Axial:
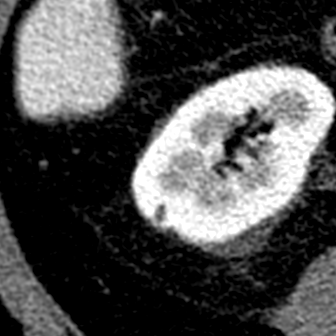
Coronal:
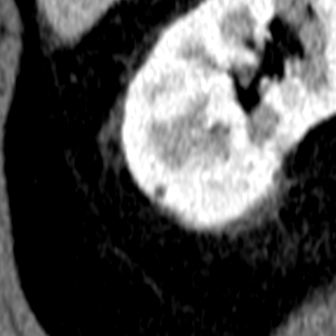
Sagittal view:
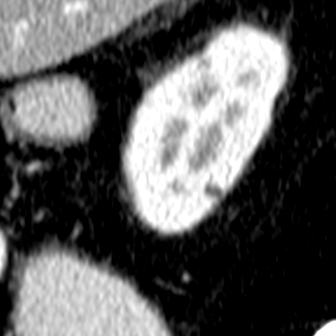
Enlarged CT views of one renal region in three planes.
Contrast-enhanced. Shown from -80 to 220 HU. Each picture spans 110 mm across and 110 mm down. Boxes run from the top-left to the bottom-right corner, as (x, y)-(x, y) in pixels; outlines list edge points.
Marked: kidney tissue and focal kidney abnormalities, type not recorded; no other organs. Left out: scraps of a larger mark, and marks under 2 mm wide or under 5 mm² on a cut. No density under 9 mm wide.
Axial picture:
Right kidney tissue: (130, 63)-(335, 254), cut through its lower pole.
8 mm focal lesion of the right kidney, posterolateral part, at (151, 201)-(168, 230).
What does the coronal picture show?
Right kidney (116, 0)-(335, 234) (cut off by the picture's edge).
Focal lesion of the right kidney, at (151, 184)-(168, 200); under 5 mm on this cut.
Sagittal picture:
Right kidney (119, 23)-(293, 238).
The right kidney has a focal lesion of 7 mm, posterior part, at (202, 181)-(227, 200).
The focal lesion at (151, 201)-(168, 230) (axial), (151, 184)-(168, 200) (coronal) and (202, 181)-(227, 200) (sagittal) is one and the same: right kidney, posterolateral part, at the junction of the lower pole and interpolar region, 4 mm wide, 8 mm deep and 5 mm tall on these cuts.